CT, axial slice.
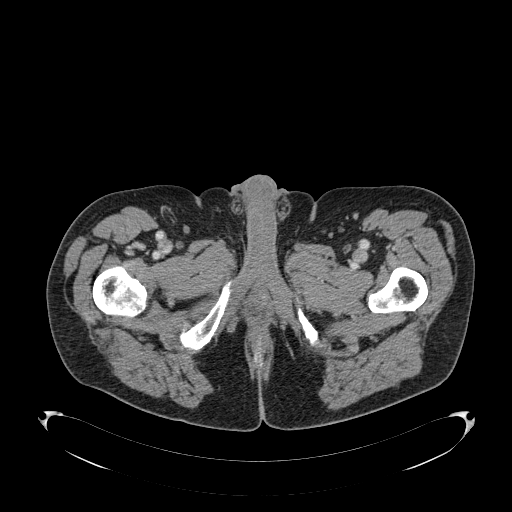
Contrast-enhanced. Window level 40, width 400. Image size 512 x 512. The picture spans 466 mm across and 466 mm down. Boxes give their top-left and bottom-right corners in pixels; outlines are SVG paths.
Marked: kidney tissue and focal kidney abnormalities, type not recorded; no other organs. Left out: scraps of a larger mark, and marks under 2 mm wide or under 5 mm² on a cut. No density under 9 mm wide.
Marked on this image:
The slice lies below the level of the kidneys, by roughly 27 cm; no kidney tissue is cut.